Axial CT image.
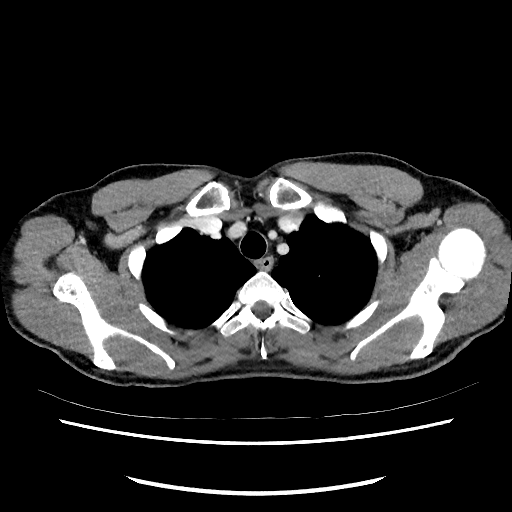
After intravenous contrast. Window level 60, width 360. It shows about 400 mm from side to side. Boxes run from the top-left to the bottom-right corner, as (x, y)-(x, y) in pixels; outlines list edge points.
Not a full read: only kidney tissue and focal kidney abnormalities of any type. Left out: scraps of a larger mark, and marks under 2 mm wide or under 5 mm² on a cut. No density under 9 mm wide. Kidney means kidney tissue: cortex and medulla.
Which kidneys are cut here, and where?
No kidney is on this slice, which lies roughly 26 cm above the level of the kidneys.
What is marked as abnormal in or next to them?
None.